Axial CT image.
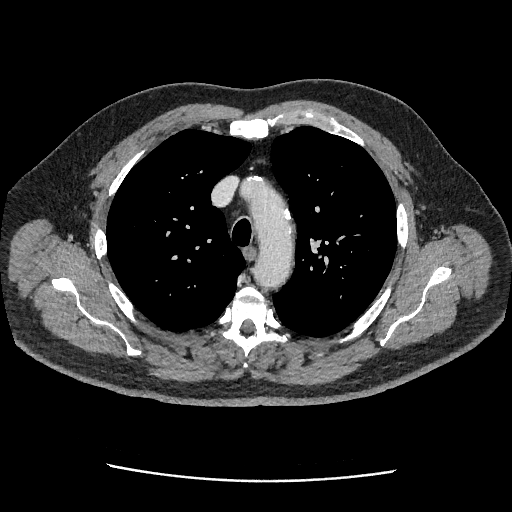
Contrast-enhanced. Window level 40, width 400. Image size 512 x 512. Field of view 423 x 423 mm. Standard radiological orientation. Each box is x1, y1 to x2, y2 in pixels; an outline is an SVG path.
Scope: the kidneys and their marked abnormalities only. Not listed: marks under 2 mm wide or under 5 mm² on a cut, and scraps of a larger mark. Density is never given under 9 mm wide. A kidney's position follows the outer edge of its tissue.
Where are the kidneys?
The slice lies above the level of the kidneys, by about 20 cm; no kidney tissue is cut.
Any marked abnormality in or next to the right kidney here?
No.
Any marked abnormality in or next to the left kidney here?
No.